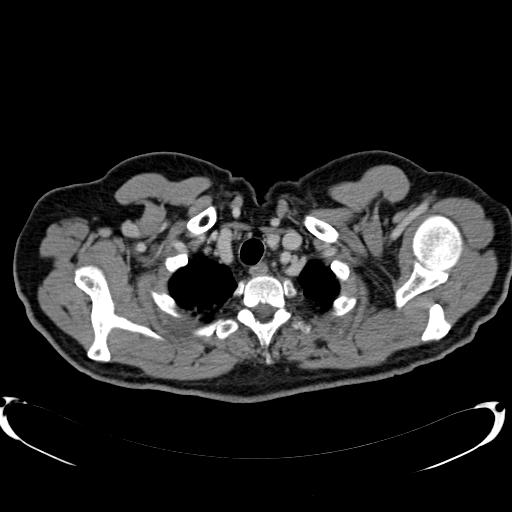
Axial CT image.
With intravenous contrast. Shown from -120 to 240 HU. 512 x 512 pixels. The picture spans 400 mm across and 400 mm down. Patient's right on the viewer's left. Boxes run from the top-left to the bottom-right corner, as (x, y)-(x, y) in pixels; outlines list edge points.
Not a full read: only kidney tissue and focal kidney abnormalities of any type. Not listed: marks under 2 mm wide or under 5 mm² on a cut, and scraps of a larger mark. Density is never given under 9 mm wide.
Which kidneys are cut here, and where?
No kidney is on this slice, which lies about 22 cm above the level of the kidneys.
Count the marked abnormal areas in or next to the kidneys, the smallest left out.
None.